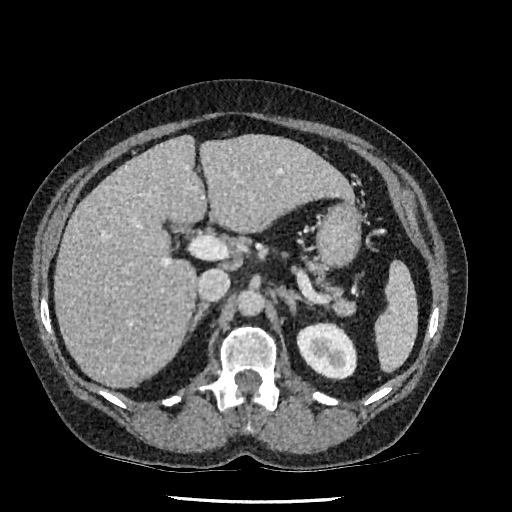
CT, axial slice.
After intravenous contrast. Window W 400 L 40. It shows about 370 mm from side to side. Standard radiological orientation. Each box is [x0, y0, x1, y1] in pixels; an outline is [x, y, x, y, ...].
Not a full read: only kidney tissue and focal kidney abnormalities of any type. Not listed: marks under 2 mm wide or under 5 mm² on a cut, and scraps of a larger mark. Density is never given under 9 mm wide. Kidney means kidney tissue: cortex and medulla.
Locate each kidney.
No right kidney on this image. The left renal parenchyma is at [296, 322, 358, 381], cut through its upper third.
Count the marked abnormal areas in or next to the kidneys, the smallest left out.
None.
No focal lesion is recorded in the left kidney on this cut.